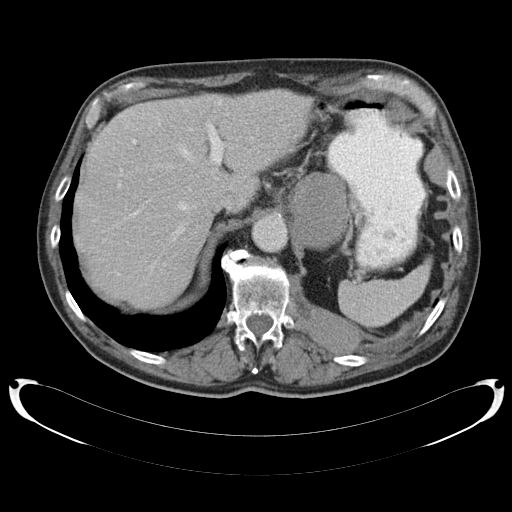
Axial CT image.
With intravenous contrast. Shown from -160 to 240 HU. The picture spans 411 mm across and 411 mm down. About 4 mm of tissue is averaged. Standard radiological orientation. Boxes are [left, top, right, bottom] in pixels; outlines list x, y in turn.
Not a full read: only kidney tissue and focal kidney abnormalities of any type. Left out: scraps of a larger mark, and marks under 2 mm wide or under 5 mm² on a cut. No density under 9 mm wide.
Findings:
The slice lies above the level of the kidneys, by less than 3 cm; no kidney tissue is cut.